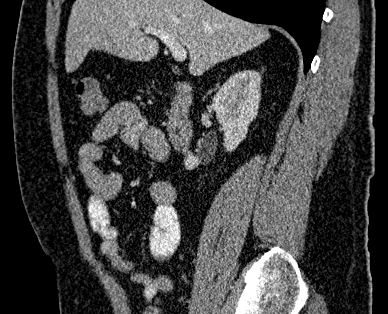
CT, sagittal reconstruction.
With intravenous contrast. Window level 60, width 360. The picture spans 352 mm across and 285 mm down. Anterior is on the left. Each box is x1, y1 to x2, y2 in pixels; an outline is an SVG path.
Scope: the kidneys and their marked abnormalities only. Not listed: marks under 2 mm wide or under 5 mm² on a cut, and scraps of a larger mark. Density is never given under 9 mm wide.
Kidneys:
Right kidney tissue: in two parts, outline M185 150H187L188 155L191 153L192 155H195L198 158L200 161L199 166L197 167L186 166L183 164L182 161L183 156L185 155Z and outline M244 70H256L261 74V98L259 101L258 114L251 123V126L246 137L232 151L227 152L225 150V134L217 121L216 113L212 105L213 98L230 76Z.
The right kidney shows no marked abnormality here.